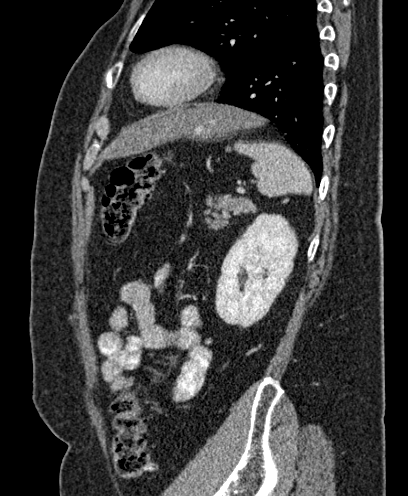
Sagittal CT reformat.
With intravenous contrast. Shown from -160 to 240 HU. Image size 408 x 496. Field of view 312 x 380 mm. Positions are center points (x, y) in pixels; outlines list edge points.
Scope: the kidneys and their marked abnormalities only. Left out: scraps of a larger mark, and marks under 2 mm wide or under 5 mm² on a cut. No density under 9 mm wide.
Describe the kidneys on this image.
Left kidney tissue: outline (262, 215) (279, 215) (289, 224) (294, 232) (296, 237) (296, 250) (293, 261) (293, 268) (265, 315) (249, 327) (242, 328) (238, 324) (226, 322) (218, 314) (216, 298) (217, 283) (221, 274) (222, 263) (225, 261) (230, 248).
No focal abnormality is recorded in the left kidney on this cut.